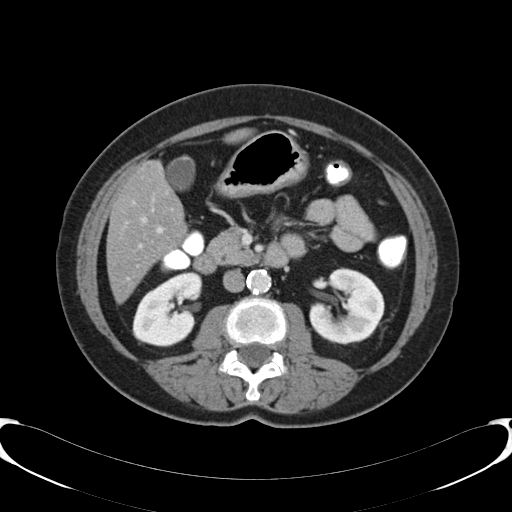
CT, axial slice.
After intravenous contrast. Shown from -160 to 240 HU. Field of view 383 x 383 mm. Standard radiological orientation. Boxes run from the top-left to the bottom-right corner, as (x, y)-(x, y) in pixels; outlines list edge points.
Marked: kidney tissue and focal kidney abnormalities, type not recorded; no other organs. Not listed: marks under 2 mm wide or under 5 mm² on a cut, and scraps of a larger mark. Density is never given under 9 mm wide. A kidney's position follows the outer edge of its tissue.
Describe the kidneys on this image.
Right kidney tissue: (131, 271)-(203, 349), cut through its middle third. Left kidney (307, 267)-(386, 346); the slice crosses its middle third.
No focal abnormality is recorded in either kidney on this cut.